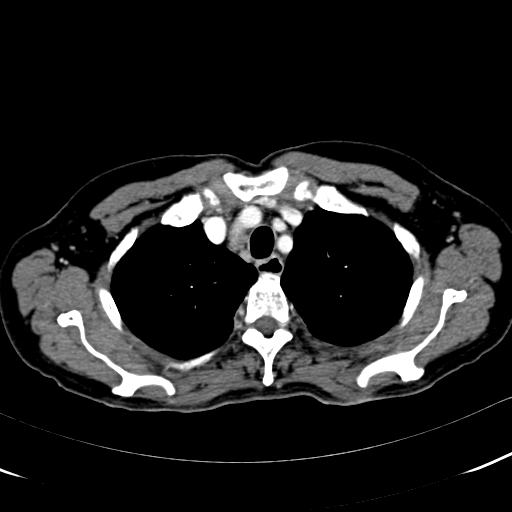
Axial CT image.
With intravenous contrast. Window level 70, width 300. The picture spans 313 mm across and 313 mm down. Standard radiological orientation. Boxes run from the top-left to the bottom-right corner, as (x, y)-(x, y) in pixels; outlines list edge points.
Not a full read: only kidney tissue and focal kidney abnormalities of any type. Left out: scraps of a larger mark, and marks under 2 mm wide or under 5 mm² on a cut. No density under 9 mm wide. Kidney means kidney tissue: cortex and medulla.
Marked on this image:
This slice is about 19 cm above the level of the kidneys and shows no kidney.